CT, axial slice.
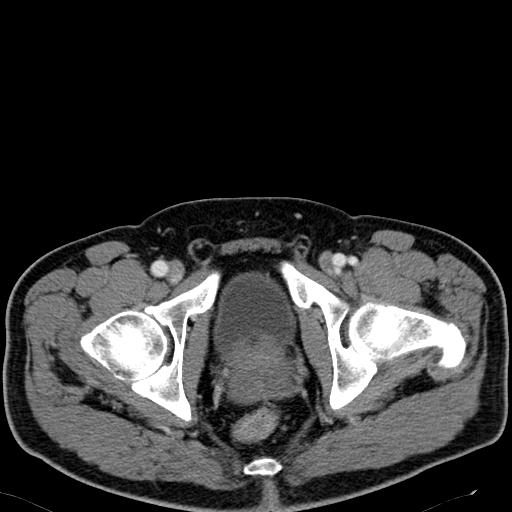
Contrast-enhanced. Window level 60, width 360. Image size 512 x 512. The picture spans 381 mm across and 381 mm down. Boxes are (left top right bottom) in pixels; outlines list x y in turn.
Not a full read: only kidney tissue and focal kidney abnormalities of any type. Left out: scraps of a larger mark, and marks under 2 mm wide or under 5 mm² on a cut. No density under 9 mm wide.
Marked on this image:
The slice lies below the level of the kidneys, by roughly 21 cm; no kidney tissue is cut.